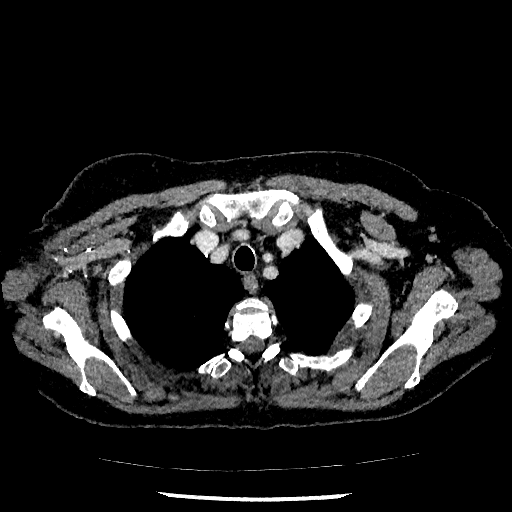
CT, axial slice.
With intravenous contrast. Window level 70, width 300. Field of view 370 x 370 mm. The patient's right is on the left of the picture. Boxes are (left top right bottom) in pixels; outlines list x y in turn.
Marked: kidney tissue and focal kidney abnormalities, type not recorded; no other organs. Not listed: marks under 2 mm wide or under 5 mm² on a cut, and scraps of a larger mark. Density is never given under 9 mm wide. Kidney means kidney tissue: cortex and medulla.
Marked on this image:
This slice is roughly 24 cm above the level of the kidneys and shows no kidney.